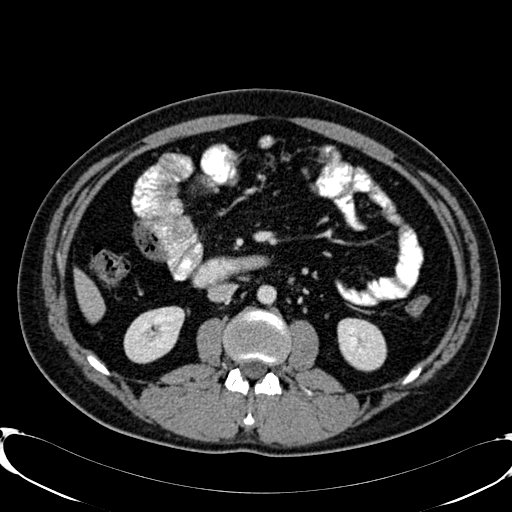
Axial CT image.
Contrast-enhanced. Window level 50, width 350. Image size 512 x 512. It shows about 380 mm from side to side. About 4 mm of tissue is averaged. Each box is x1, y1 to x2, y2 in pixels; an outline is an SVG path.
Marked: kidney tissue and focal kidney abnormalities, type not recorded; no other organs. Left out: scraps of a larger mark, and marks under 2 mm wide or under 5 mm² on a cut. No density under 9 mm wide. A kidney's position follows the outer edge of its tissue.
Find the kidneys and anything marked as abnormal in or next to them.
The right renal parenchyma is at x1=122 y1=304 x2=187 y2=364; the slice crosses its lower pole. Left kidney tissue: x1=336 y1=316 x2=388 y2=372, cut through its lower pole.
No abnormality is recorded in either kidney on this cut.